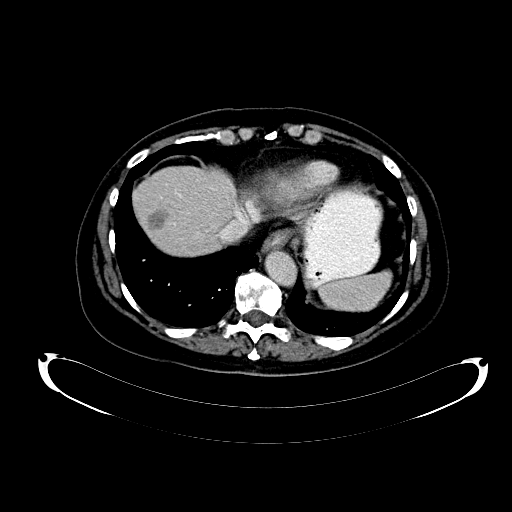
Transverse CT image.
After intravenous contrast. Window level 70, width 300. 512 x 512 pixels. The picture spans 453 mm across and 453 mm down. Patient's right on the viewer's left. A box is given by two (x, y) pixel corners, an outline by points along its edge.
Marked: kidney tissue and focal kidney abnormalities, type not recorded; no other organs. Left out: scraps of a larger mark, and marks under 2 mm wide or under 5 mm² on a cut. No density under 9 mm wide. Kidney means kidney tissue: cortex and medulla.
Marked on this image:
The slice lies above the level of the kidneys, by roughly 6 cm; no kidney tissue is cut.